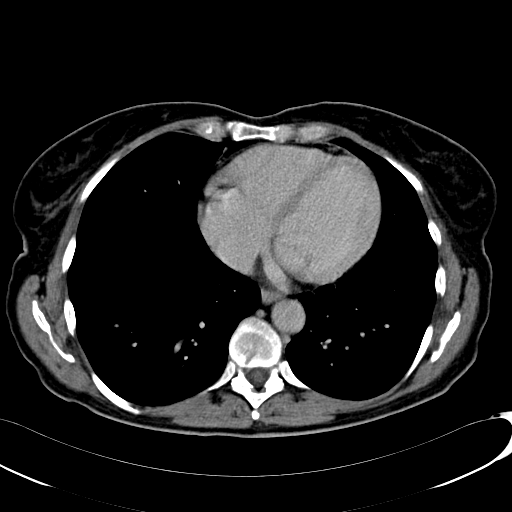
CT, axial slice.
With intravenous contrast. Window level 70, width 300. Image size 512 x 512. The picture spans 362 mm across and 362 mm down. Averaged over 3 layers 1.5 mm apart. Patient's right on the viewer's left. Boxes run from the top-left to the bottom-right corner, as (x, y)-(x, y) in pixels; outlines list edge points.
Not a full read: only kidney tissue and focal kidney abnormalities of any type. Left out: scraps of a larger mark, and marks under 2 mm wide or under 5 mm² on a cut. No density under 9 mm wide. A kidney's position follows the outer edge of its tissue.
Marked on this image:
The slice lies above the level of the kidneys, by about 6 cm; no kidney tissue is cut.